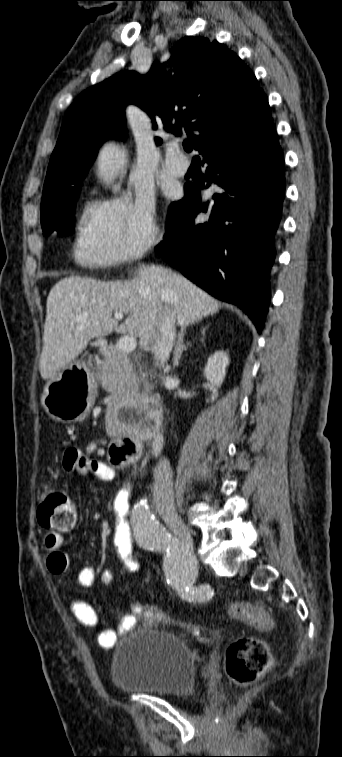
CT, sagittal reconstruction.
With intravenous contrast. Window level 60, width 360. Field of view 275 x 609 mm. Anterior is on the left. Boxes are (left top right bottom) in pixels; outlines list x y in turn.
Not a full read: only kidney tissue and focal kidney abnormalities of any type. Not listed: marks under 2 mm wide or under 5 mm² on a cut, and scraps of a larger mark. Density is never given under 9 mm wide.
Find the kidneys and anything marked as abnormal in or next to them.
The right renal parenchyma is at (203 348 231 390).